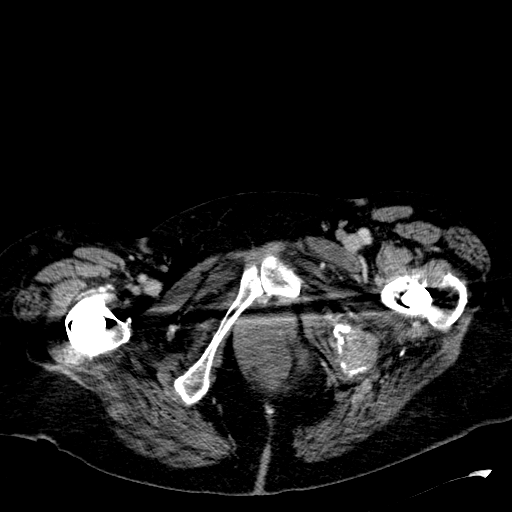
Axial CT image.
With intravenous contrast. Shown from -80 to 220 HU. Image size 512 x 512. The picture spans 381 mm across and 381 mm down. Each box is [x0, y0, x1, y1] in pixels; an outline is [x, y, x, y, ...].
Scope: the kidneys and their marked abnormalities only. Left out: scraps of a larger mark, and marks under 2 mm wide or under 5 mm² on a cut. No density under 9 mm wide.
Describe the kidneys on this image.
The slice lies below the level of the kidneys, by roughly 18 cm; no kidney tissue is cut.